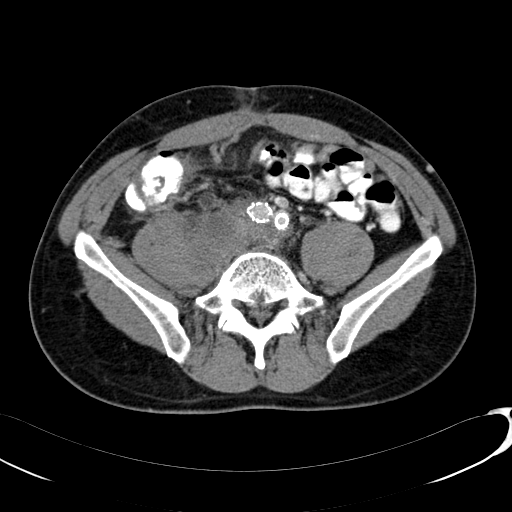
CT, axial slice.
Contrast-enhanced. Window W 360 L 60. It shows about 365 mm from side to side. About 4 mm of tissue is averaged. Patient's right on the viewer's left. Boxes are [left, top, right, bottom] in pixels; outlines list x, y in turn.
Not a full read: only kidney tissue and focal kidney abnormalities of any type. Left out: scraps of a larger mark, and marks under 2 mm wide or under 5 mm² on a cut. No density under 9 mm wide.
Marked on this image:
This slice is about 6 cm below the level of the kidneys and shows no kidney.